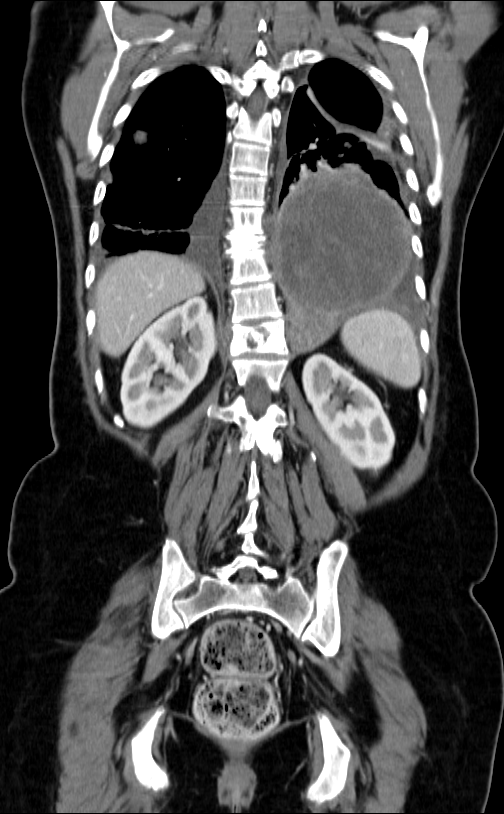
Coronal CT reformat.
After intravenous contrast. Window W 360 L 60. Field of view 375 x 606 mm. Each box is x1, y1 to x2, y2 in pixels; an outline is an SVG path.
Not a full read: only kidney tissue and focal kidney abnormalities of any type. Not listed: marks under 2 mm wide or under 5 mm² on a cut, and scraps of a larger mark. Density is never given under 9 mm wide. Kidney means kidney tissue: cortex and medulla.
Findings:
Right kidney tissue: x1=118 y1=294 x2=218 y2=430. Left kidney tissue: x1=301 y1=351 x2=397 y2=472.
No focal abnormality is marked in either kidney on this image.